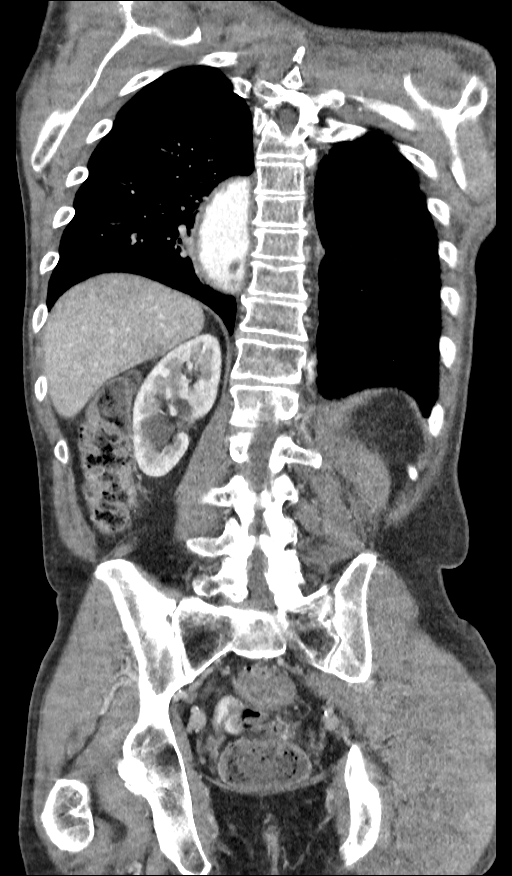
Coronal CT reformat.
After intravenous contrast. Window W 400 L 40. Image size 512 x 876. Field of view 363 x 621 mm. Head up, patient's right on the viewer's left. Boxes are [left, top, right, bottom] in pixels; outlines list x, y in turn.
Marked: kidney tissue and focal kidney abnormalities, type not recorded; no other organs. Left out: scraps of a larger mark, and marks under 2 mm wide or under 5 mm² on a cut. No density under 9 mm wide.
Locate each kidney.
Right kidney tissue: outline [205, 332, 212, 334, 218, 341, 221, 352, 220, 380, 216, 398, 208, 413, 204, 417, 197, 419, 192, 417, 189, 405, 179, 393, 175, 392, 172, 396, 163, 396, 160, 399, 159, 407, 154, 410, 151, 415, 141, 423, 140, 429, 143, 438, 147, 439, 150, 442, 153, 442, 155, 449, 157, 451, 161, 451, 169, 444, 169, 441, 175, 434, 180, 431, 184, 431, 188, 437, 188, 446, 186, 452, 180, 461, 167, 475, 161, 477, 150, 477, 142, 471, 137, 462, 132, 440, 133, 411, 138, 394, 149, 374, 165, 355, 179, 345]. No left kidney on this image.
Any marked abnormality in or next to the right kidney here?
Yes. 30 by 25 mm focal abnormality of the right kidney, outline [157, 408, 161, 408, 165, 412, 170, 412, 172, 416, 166, 417, 161, 422, 165, 423, 168, 426, 173, 425, 175, 426, 167, 441, 169, 445, 164, 448, 162, 451, 157, 451, 152, 442, 149, 442, 146, 439, 143, 439, 140, 430, 141, 422, 145, 418, 148, 417, 153, 410]; about 20 HU inside, lower than the kidney tissue beside it (about 115 HU).
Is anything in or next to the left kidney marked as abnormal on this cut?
No.